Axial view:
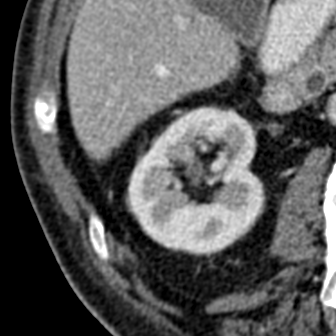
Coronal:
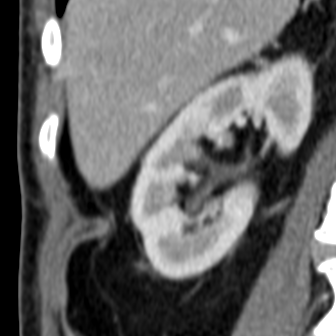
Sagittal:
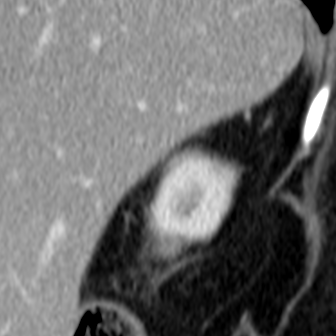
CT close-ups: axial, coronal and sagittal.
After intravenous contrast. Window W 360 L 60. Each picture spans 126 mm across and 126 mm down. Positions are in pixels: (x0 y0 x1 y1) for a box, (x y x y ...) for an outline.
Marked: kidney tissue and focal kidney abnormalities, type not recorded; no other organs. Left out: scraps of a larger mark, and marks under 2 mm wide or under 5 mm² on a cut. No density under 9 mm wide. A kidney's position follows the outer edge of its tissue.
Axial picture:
Right kidney (126 106 267 260).
The right kidney shows no marked focal lesion here.
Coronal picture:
The right renal parenchyma is at (128 54 316 284).
No focal lesion is recorded in the right kidney on this cut.
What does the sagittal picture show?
Right kidney (149 151 240 250).
No focal abnormality is marked in the right kidney on this image.